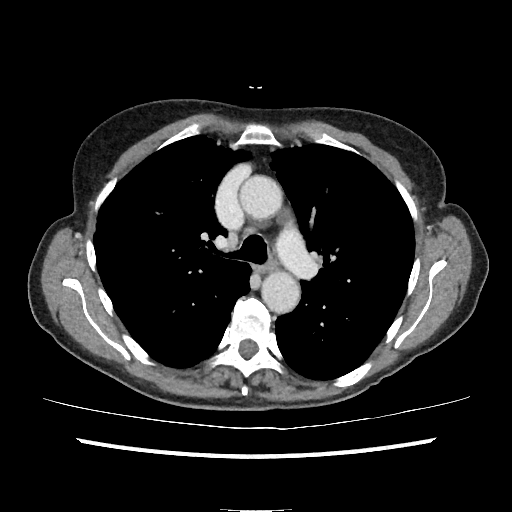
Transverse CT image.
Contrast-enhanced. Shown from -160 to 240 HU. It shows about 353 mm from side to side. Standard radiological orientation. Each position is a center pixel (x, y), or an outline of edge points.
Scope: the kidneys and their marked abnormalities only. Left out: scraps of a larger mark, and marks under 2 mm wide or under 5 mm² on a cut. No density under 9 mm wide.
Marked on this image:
The slice lies above the level of the kidneys, by about 17 cm; no kidney tissue is cut.